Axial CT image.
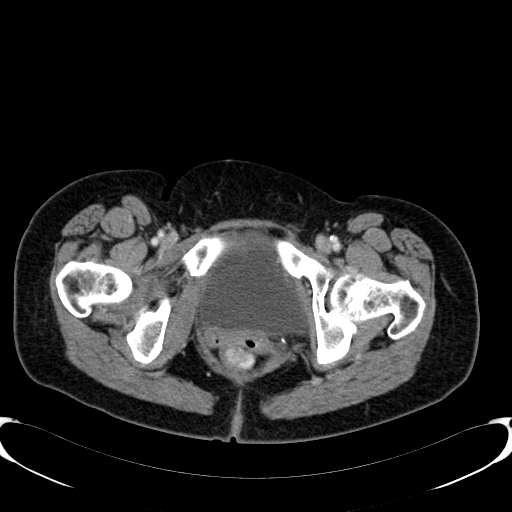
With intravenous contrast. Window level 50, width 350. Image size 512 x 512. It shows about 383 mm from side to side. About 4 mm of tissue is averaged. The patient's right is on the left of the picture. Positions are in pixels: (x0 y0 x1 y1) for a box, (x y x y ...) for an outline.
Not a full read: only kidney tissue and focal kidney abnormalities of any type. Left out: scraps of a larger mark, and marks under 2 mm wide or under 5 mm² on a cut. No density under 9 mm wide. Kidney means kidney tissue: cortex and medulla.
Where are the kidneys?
This slice is roughly 18 cm below the level of the kidneys and shows no kidney.
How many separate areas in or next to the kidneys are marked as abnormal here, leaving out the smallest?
None.